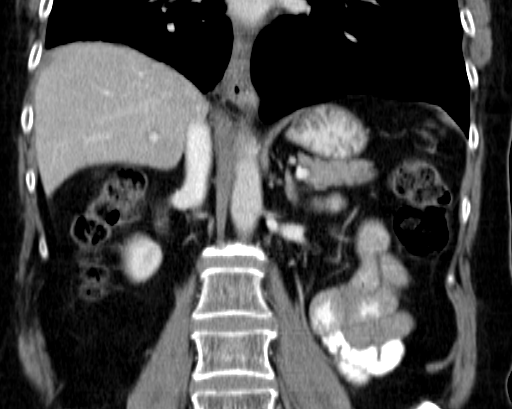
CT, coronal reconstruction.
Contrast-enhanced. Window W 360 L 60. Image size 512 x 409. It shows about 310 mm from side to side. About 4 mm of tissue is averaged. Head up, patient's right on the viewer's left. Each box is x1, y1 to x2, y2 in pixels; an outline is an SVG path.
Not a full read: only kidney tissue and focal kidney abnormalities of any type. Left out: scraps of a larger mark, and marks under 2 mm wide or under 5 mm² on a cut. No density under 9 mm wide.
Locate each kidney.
The right renal parenchyma is at x1=123 y1=236 x2=164 y2=282. The left kidney is not seen on this cut.
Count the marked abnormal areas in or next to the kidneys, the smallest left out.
None.
The right kidney shows no marked lesion here.